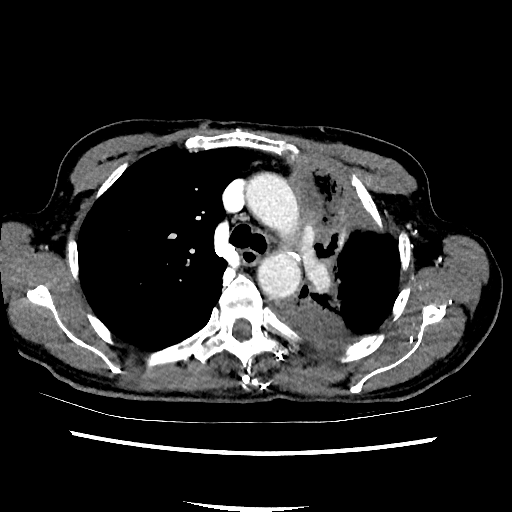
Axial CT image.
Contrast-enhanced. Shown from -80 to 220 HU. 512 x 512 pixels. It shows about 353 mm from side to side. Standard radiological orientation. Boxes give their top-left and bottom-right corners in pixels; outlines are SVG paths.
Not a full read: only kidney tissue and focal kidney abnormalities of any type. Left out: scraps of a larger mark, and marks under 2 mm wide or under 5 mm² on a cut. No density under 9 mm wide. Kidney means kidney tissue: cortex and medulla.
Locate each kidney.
The slice lies above the level of the kidneys, by roughly 17 cm; no kidney tissue is cut.
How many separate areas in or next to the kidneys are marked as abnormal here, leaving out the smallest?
None.